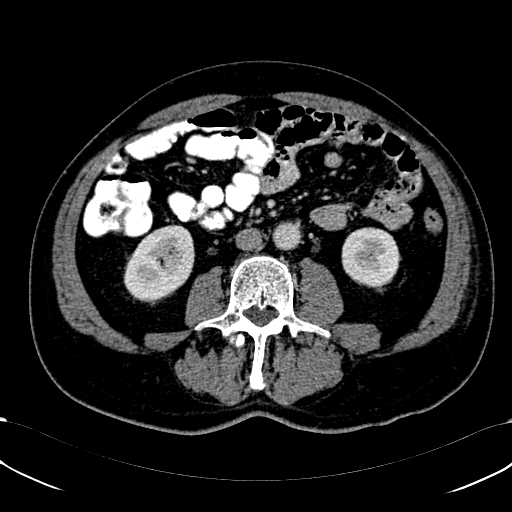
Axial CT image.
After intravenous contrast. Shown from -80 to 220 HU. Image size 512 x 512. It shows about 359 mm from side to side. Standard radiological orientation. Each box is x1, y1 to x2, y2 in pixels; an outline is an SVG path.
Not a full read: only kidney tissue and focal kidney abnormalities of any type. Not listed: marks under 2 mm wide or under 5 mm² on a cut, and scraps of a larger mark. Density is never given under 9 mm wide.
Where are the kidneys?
Right kidney tissue: x1=122 y1=225 x2=197 y2=306, at the level of its lower third. The left renal parenchyma is at x1=339 y1=226 x2=403 y2=292; the slice crosses its lower third.
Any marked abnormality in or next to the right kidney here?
No. The right kidney shows no marked abnormality here.
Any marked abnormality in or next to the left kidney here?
No. No focal abnormality is marked in the left kidney on this image.